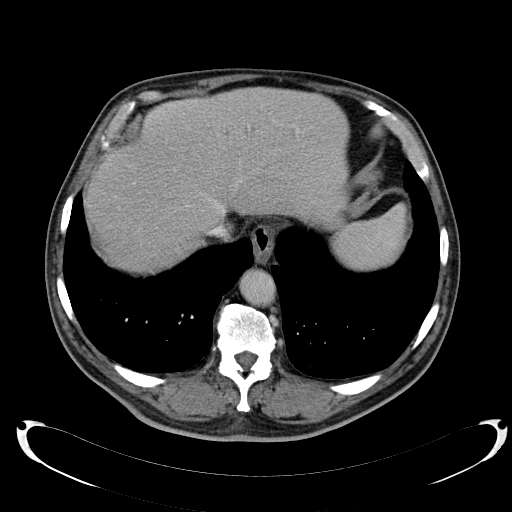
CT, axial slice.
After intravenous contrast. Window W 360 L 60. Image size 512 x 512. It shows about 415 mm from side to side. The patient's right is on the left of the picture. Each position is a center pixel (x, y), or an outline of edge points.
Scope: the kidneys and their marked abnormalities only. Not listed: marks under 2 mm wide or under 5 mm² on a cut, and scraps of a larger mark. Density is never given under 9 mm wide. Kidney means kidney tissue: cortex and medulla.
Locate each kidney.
No kidney is on this slice, which lies about 6 cm above the level of the kidneys.
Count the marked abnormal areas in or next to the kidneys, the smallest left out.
None.